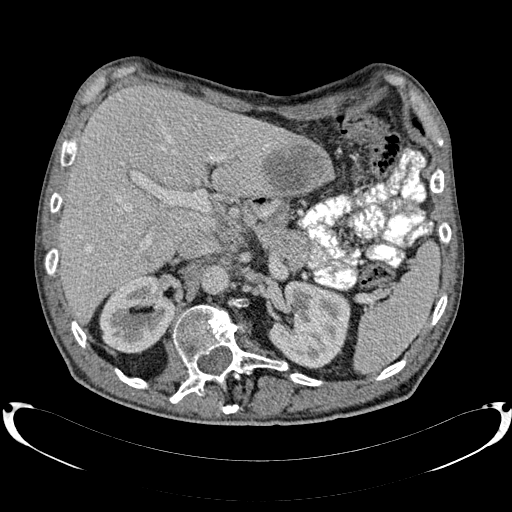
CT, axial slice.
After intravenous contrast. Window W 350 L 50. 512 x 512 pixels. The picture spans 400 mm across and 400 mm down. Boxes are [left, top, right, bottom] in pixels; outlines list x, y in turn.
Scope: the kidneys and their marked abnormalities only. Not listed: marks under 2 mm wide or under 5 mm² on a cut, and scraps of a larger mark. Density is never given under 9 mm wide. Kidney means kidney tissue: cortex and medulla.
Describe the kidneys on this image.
The right renal parenchyma is at [98, 274, 177, 355]. Left kidney [266, 280, 351, 371], at the level of its interpolar region.
No abnormality is recorded in either kidney on this cut.